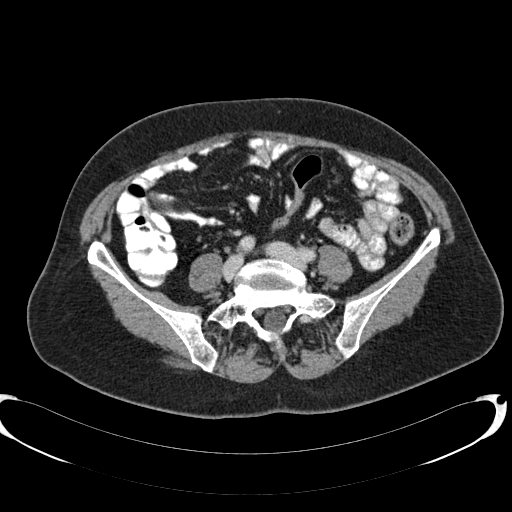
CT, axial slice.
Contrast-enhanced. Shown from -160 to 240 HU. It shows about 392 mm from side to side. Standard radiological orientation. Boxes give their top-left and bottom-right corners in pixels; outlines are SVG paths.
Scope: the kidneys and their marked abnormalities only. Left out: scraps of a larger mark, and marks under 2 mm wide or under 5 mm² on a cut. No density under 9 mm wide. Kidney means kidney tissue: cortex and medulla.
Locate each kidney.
No kidney is on this slice, which lies roughly 4 cm below the level of the kidneys.
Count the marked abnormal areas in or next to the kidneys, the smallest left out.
None.